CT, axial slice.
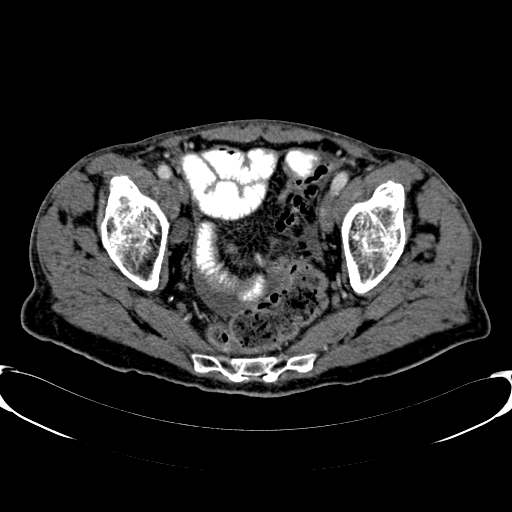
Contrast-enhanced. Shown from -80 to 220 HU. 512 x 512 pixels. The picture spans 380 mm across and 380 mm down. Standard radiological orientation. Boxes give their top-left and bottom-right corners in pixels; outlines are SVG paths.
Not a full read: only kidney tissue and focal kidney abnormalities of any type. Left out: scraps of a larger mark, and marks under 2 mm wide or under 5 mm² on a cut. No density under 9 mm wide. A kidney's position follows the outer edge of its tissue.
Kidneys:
No kidney is on this slice, which lies roughly 16 cm below the level of the kidneys.